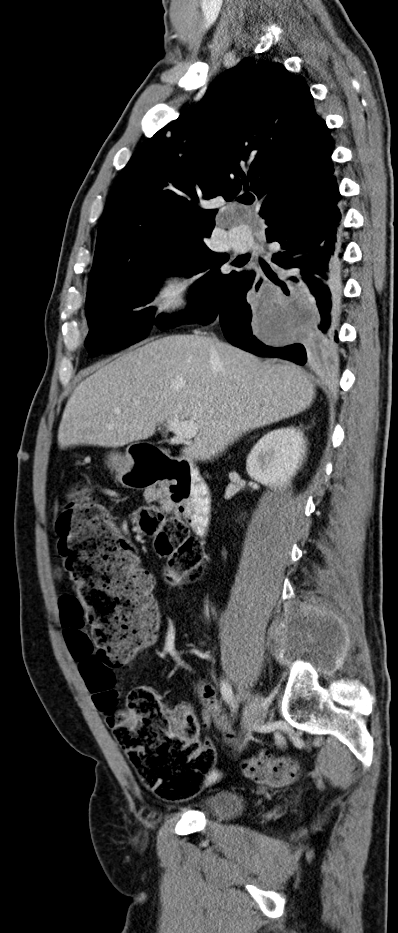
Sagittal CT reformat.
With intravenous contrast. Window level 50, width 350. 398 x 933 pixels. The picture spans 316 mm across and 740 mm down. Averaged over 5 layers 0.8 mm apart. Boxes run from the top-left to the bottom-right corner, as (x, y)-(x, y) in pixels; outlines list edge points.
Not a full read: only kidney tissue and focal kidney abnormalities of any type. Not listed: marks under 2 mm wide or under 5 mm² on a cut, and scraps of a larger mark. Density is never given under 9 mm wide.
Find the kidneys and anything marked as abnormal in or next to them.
Right kidney tissue: (244, 426)-(309, 489).
No lesion is recorded in the right kidney on this cut.